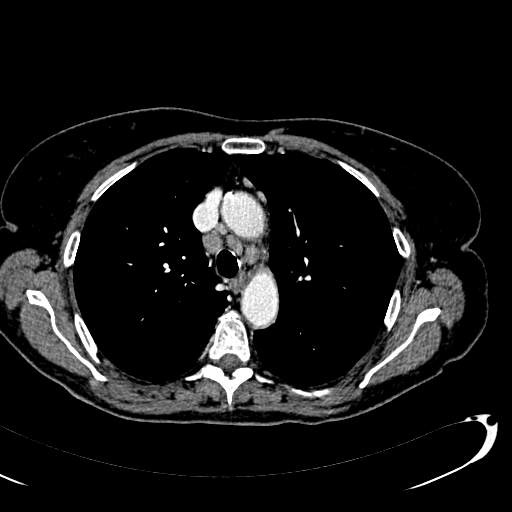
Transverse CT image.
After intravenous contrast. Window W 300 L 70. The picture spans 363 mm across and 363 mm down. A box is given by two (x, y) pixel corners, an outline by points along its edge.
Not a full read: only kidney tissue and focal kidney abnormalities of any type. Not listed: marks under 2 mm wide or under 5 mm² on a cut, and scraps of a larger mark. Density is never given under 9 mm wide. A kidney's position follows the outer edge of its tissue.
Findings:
The slice lies above the level of the kidneys, by roughly 18 cm; no kidney tissue is cut.